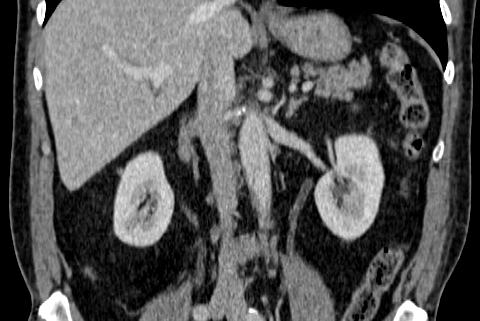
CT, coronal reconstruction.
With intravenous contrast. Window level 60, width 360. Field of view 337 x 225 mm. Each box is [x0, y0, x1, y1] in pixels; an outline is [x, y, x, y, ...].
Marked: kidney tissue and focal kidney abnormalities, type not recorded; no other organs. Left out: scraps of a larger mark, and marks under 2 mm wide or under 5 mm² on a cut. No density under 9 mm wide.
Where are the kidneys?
The right renal parenchyma is at [111, 152, 175, 250]. Left kidney tissue: [313, 133, 385, 244].
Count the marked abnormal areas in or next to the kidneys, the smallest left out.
None.
No abnormality is recorded in either kidney on this cut.